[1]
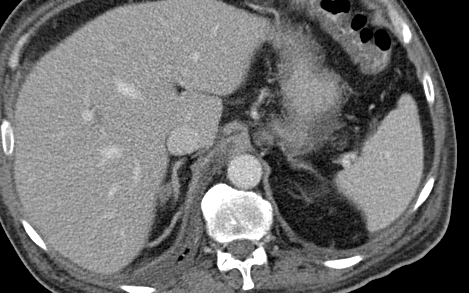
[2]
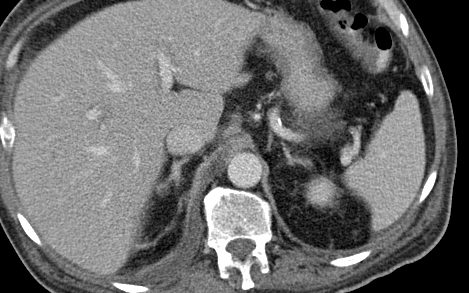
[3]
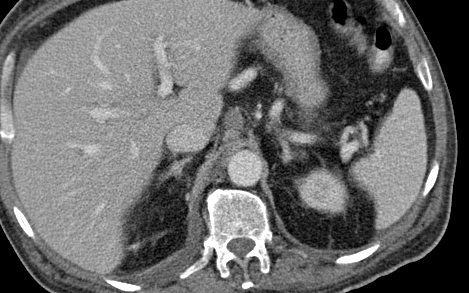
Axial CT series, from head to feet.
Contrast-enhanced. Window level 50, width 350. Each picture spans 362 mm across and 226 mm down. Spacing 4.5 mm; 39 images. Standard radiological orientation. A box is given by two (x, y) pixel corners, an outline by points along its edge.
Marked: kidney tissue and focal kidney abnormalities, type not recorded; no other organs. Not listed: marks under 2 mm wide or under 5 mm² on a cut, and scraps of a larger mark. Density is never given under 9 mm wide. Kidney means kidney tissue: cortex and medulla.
The left kidney comes into view on image 2. Image 3: left kidney (295, 168)-(349, 215). No focal abnormality is marked on images 1 to 3.
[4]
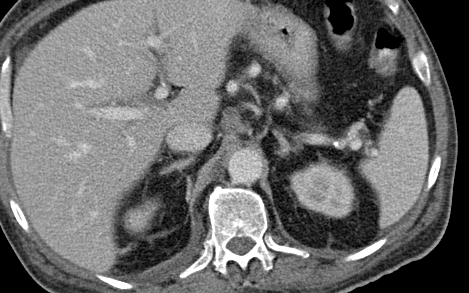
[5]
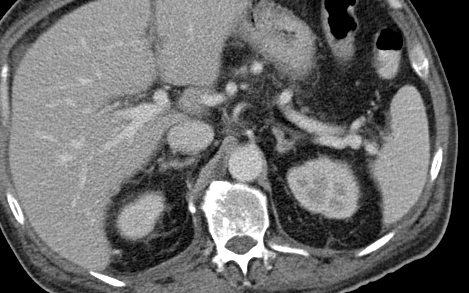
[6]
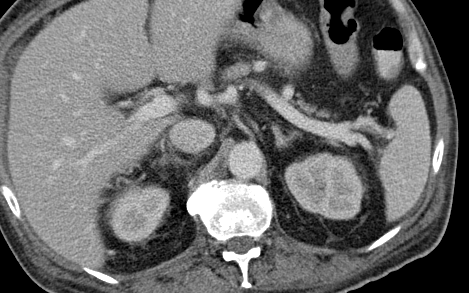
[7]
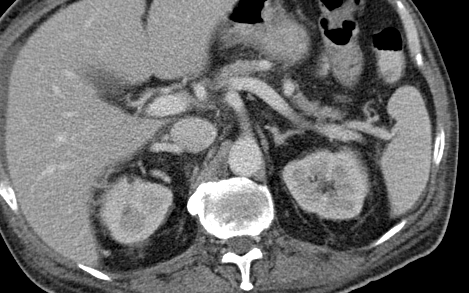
The right kidney comes into view on image 4. Image 5: right kidney (116, 191)-(166, 240) and left kidney (286, 156)-(361, 220). A focal abnormality on the right continues beyond image 7.
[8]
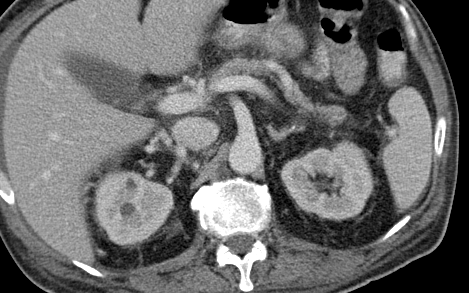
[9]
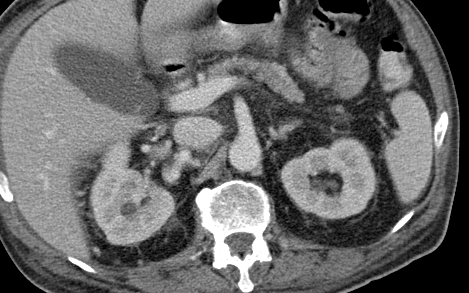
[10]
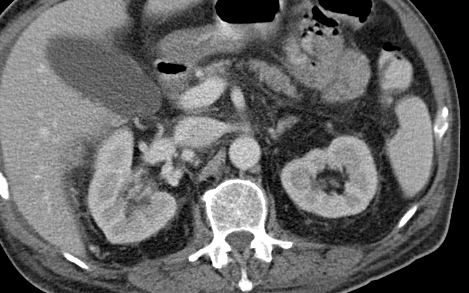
On image 9, right kidney (90, 139)-(177, 247) and left kidney (279, 137)-(378, 220). 1.0 x 0.9 cm focal abnormality of the right kidney, on images 7 to 8, widest on image 8 at (125, 177)-(139, 191); attenuation near 15 HU, close to water in density, hypodense to the adjacent parenchyma (95 HU). Another focal abnormality on the right continues beyond image 10.
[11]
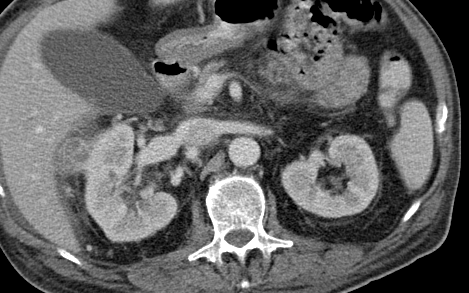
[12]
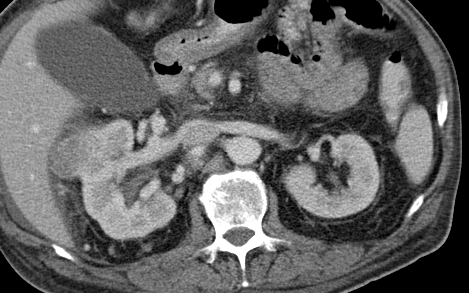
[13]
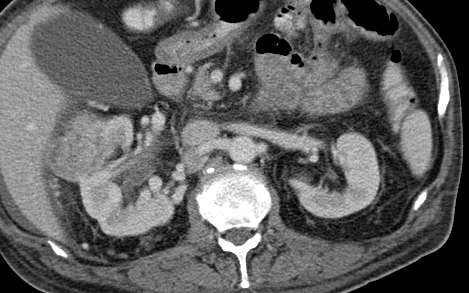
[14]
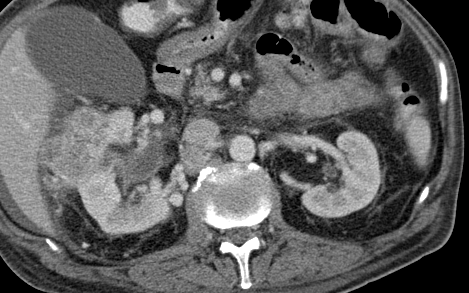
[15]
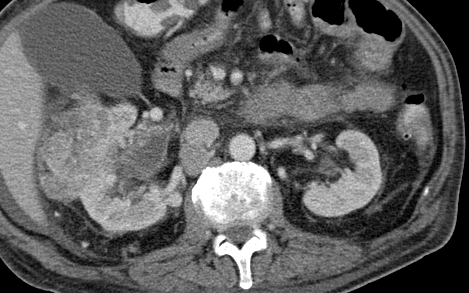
Image 13: right kidney outline (117, 115) (127, 115) (132, 121) (133, 129) (133, 140) (131, 145) (128, 147) (119, 146) (109, 156) (110, 161) (119, 162) (116, 168) (120, 171) (118, 176) (114, 179) (114, 181) (121, 192) (123, 206) (125, 208) (136, 207) (144, 203) (146, 200) (150, 198) (156, 198) (159, 195) (167, 196) (174, 206) (174, 211) (171, 218) (165, 224) (160, 225) (139, 236) (118, 237) (111, 236) (105, 233) (102, 230) (100, 224) (87, 212) (83, 203) (83, 198) (81, 196) (80, 189) (77, 185) (73, 183) (82, 183) (90, 180) (98, 175) (103, 169) (107, 149) (109, 146) (110, 135) (110, 133) (103, 119) (111, 119) and left kidney (287, 131)-(382, 220). The right kidney shows a focal abnormality that goes on past image 15.
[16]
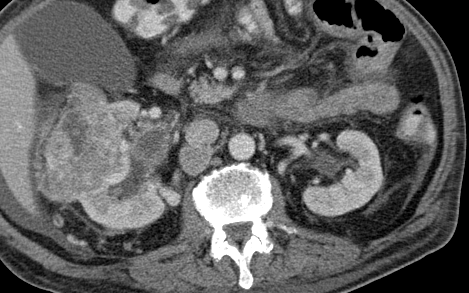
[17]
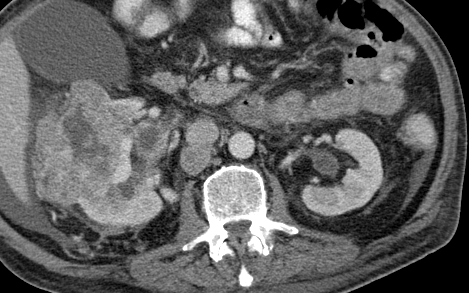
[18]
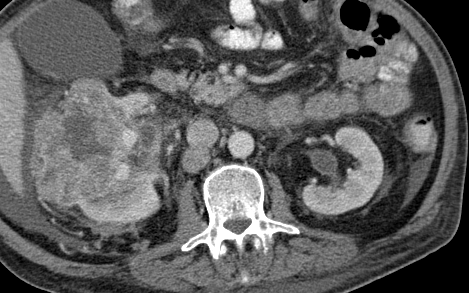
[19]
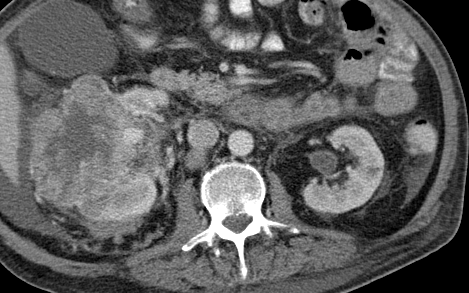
Image 18: left kidney (301, 126)-(386, 217). 0.9 x 0.4 cm focal abnormality of the left kidney, lateral part, at the junction of the lower pole and interpolar region, seen on image 19, (367, 167)-(381, 175). The right kidney shows a focal abnormality that goes on past image 19.
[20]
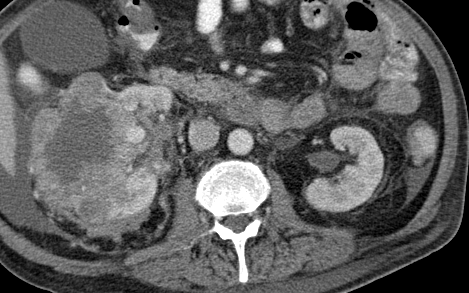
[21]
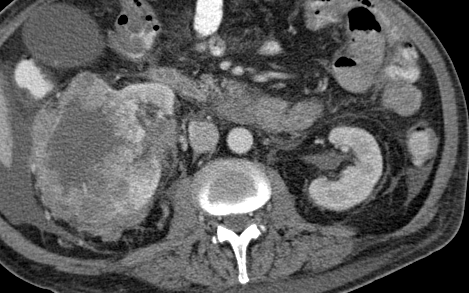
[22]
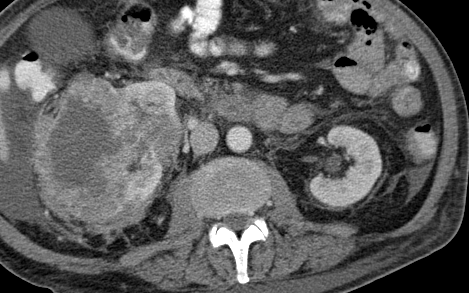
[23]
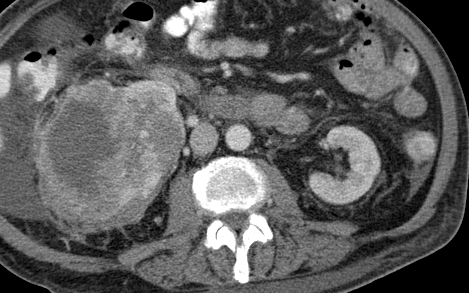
On image 22, left kidney (308, 124)-(384, 210). A focal abnormality on the right continues beyond image 23.
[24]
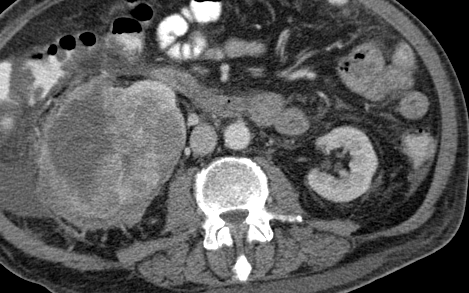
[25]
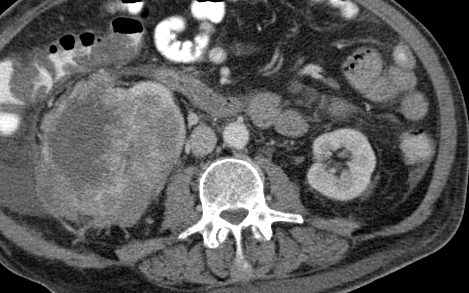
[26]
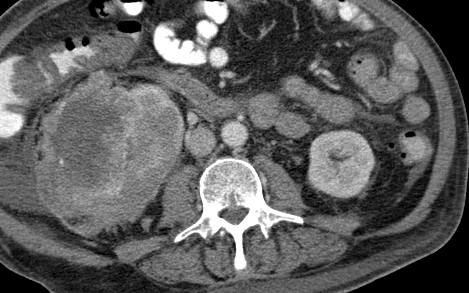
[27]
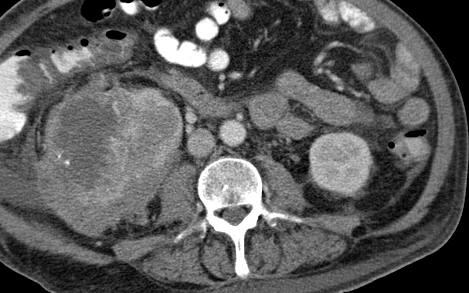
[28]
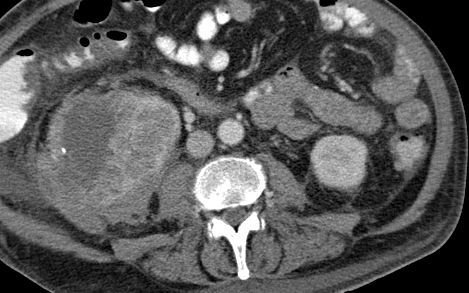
On image 25, left kidney (305, 127)-(378, 202). The right kidney shows a focal abnormality that goes on past image 28.
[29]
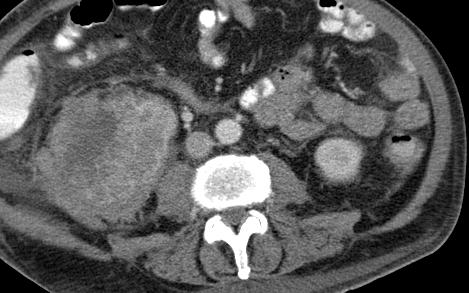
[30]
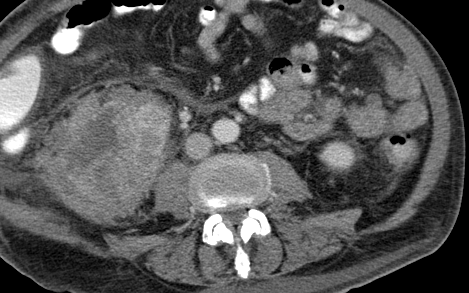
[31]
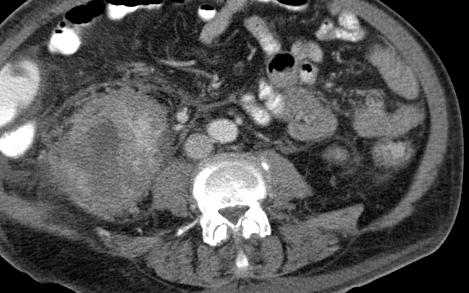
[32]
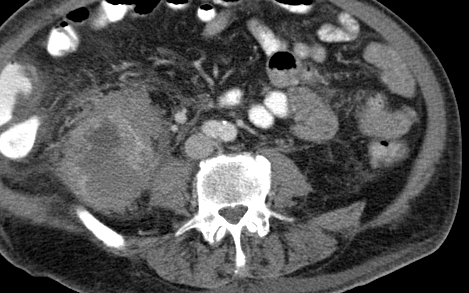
On image 30, left kidney (318, 140)-(357, 172). A focal abnormality on the right continues beyond image 32. Left kidney: last seen on image 31.
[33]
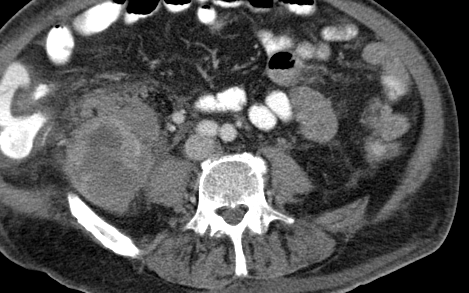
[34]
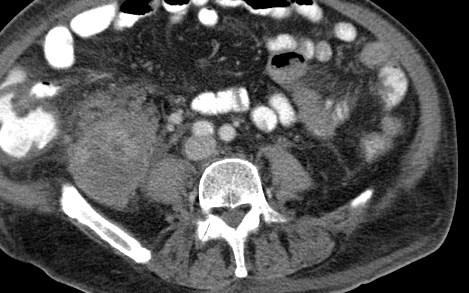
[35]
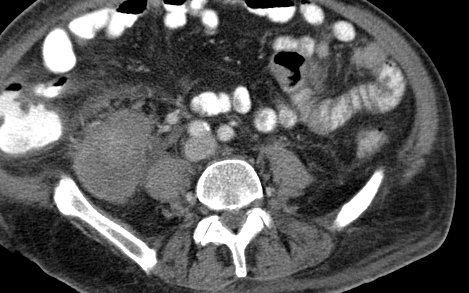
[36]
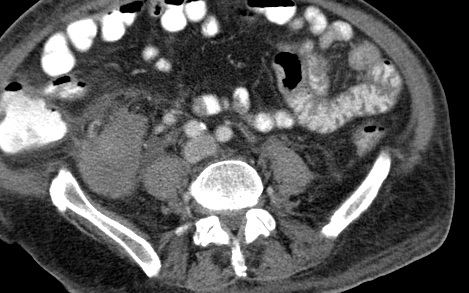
The right kidney shows a focal abnormality that goes on past image 36.
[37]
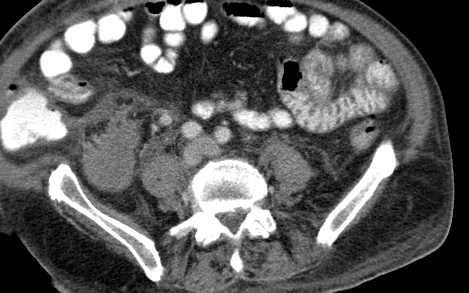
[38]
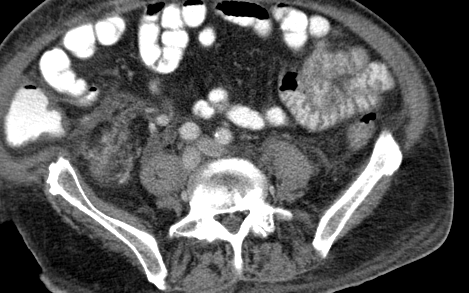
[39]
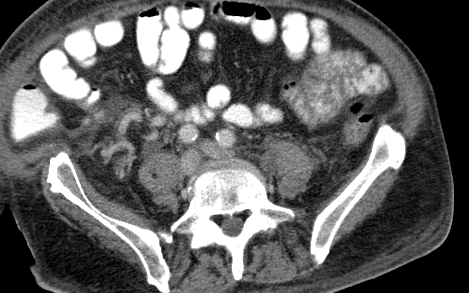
The right kidney has a focal abnormality of 13.1 x 11.1 cm, seen from image 10 to 38; on image 24 it is at outline (102, 75) (106, 75) (112, 80) (114, 86) (119, 88) (129, 88) (138, 82) (155, 82) (168, 89) (175, 98) (177, 109) (183, 119) (185, 133) (184, 150) (168, 180) (151, 202) (138, 224) (114, 229) (85, 230) (64, 220) (58, 219) (51, 213) (40, 197) (37, 191) (39, 142) (41, 139) (46, 116) (56, 100) (69, 89) (81, 85) (89, 80); average density 50 HU. The right kidney ends on image 38.
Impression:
Right kidney: about 200 mL of kidney tissue, two marked focal abnormalities.
The left kidney measures about 14 cm from pole to pole (tissue volume about 260 mL), with one marked focal abnormality.